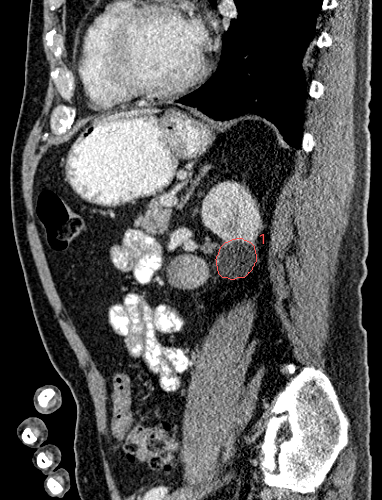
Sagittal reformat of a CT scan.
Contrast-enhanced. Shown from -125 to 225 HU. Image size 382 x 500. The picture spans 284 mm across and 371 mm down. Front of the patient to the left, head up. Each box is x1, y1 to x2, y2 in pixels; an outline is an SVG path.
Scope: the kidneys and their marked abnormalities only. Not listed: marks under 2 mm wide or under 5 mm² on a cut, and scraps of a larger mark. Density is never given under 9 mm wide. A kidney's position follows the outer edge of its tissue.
Left kidney tissue: outline M225 182L239 183L248 193L252 202L259 212L261 227L254 243L256 250L254 252L253 247L251 245L241 240L234 241L223 245L224 240L204 226L202 223L201 210L208 194L218 183Z.
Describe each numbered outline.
1. The left kidney has a lesion of 31 mm, mean about -20 HU, lower than the kidney tissue beside it (about 100 HU).